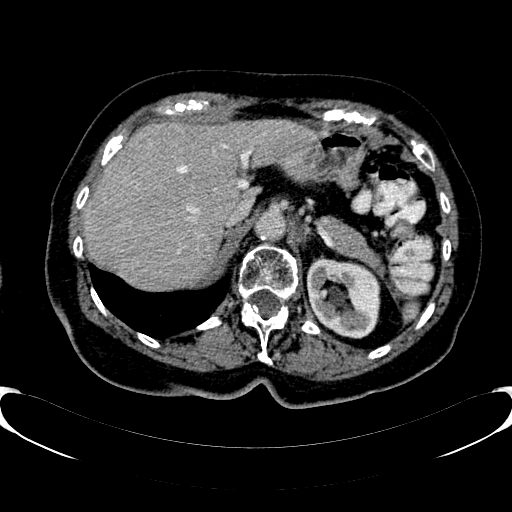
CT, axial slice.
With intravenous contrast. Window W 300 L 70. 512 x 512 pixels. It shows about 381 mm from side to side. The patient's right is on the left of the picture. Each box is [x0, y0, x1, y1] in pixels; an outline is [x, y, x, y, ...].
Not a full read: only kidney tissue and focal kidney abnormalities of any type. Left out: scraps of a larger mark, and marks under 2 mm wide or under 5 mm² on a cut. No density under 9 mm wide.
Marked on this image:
The right kidney is not seen on this cut. Left kidney tissue: outline [322, 259, 331, 260, 336, 263, 342, 264, 358, 264, 361, 267, 367, 269, 377, 280, 379, 285, 379, 311, 377, 324, 364, 337, 360, 339, 354, 339, 353, 337, 346, 337, 323, 324, 310, 303, 307, 289, 307, 273, 314, 263].
No focal abnormality is marked in the left kidney on this image.